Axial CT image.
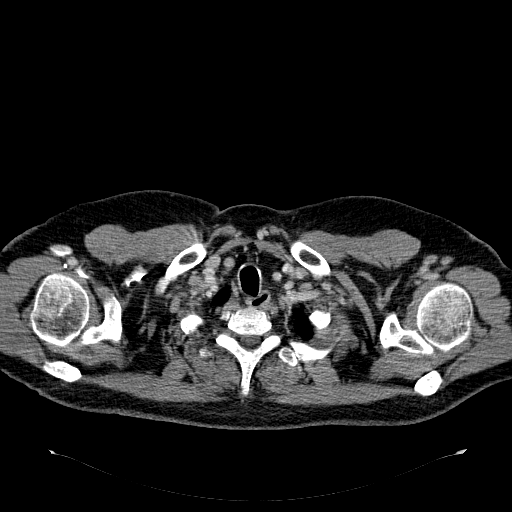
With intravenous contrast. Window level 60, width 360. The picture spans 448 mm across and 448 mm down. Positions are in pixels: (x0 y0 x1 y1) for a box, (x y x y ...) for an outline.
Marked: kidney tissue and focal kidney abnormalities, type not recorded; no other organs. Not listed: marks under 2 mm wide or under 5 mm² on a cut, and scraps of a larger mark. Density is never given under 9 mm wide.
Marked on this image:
This slice is roughly 28 cm above the level of the kidneys and shows no kidney.